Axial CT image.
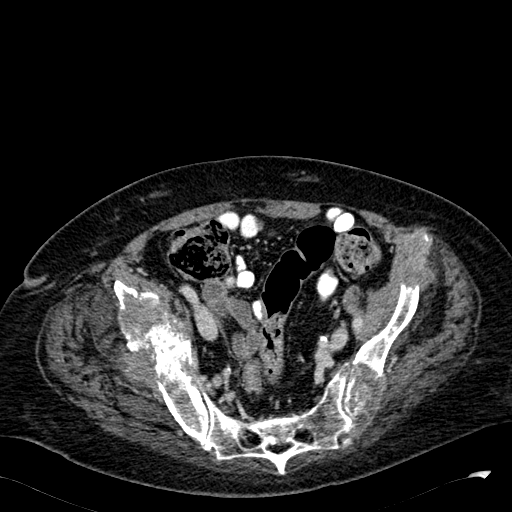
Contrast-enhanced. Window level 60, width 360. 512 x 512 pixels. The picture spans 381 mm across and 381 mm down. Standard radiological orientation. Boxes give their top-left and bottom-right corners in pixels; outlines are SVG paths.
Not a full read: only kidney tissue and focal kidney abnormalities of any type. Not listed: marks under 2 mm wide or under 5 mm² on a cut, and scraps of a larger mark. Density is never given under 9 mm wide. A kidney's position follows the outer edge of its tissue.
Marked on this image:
No kidney is on this slice, which lies about 8 cm below the level of the kidneys.